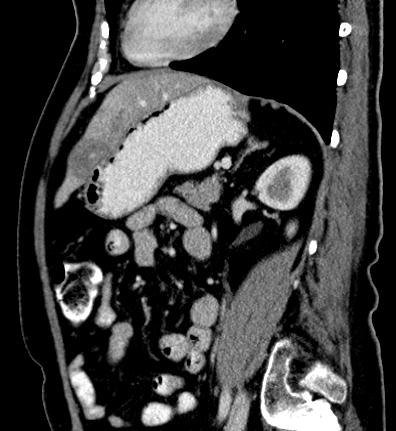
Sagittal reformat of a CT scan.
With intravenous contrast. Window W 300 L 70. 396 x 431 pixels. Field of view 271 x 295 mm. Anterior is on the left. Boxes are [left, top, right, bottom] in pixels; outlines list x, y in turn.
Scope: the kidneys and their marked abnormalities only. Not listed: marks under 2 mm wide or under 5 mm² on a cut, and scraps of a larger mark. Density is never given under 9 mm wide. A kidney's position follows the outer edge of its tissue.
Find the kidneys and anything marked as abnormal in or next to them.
The left renal parenchyma is at [253, 154, 314, 212].
No focal abnormality is marked in the left kidney on this image.